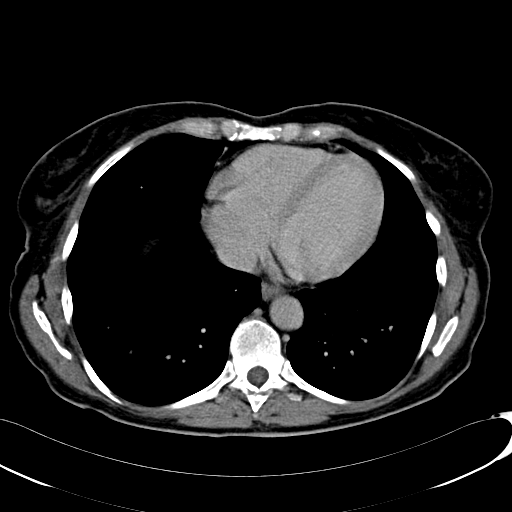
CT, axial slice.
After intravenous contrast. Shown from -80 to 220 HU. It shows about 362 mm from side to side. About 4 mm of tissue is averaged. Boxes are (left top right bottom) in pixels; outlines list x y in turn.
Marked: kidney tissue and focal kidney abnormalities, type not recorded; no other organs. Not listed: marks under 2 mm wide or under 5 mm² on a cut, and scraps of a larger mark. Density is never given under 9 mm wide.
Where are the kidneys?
This slice is about 5 cm above the level of the kidneys and shows no kidney.
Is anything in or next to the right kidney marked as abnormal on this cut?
No.
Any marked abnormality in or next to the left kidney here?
No.